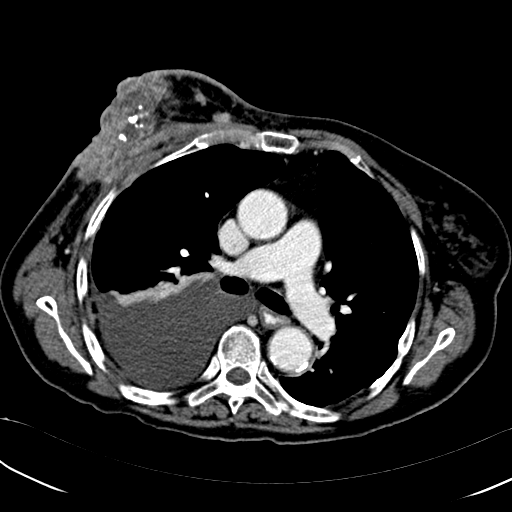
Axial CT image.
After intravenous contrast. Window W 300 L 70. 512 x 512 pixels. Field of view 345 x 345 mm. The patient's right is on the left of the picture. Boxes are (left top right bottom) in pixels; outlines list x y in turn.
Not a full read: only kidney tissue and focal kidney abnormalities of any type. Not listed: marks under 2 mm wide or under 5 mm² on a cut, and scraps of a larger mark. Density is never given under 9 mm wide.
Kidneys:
No kidney is on this slice, which lies about 14 cm above the level of the kidney.